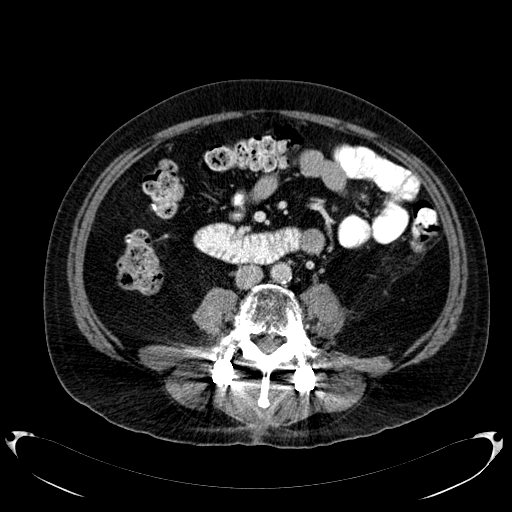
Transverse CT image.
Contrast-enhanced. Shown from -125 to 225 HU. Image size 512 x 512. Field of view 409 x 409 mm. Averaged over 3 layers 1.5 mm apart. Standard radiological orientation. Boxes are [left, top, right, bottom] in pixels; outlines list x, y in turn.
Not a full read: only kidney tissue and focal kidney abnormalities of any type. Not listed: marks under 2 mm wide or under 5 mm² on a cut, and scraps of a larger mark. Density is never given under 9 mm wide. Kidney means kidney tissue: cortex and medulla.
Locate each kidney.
No kidney is on this slice, which lies less than 3 cm below the level of the kidneys.
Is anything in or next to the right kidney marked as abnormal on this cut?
No.
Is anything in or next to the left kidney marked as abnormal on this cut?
No.